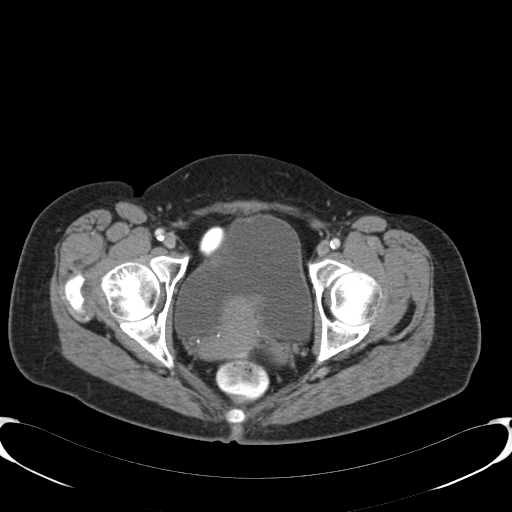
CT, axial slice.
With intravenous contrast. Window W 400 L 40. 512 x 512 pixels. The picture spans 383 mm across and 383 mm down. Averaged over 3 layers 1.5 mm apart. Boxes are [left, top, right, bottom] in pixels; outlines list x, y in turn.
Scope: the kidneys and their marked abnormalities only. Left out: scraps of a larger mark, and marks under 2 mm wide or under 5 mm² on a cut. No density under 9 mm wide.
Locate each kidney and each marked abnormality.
This slice is roughly 15 cm below the level of the kidneys and shows no kidney.